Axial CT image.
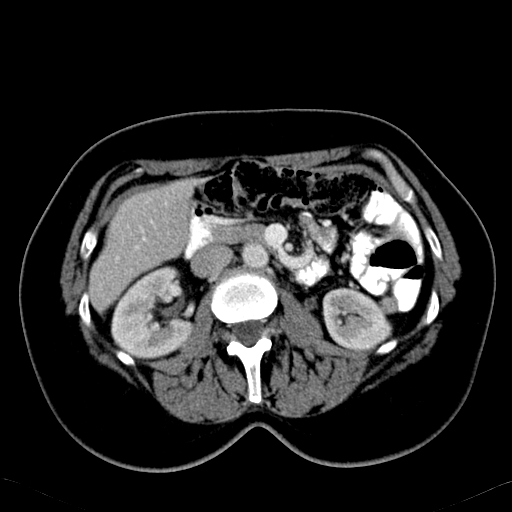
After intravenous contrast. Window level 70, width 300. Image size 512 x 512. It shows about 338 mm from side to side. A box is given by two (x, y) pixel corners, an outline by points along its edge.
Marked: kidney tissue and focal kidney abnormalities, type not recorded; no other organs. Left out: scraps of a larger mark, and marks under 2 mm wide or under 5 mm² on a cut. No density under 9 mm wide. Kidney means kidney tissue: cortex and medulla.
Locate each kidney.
Right kidney tissue: outline (163, 268) (174, 269) (177, 273) (177, 277) (168, 290) (168, 296) (167, 293) (165, 292) (157, 295) (153, 299) (154, 304) (151, 310) (148, 312) (148, 314) (151, 316) (151, 320) (149, 322) (149, 328) (153, 332) (159, 328) (167, 328) (169, 323) (172, 321) (187, 322) (192, 324) (193, 328) (187, 340) (173, 352) (165, 356) (150, 359) (135, 358) (121, 350) (112, 338) (112, 321) (116, 308) (125, 294) (138, 281) (151, 273), at the level of its middle third. Left kidney tissue: outline (343, 288) (355, 290) (375, 301) (380, 306) (386, 318) (389, 321) (391, 325) (391, 332) (389, 336) (375, 347) (367, 350) (346, 349) (337, 343) (329, 335) (324, 324) (323, 297) (329, 291); the slice crosses its lower third.
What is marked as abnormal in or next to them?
No focal abnormality is marked in either kidney on this image.